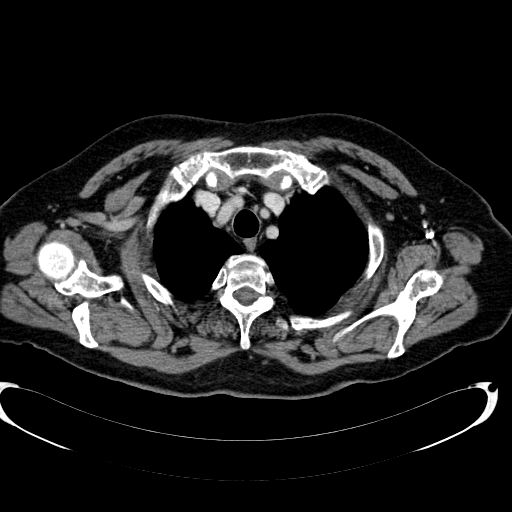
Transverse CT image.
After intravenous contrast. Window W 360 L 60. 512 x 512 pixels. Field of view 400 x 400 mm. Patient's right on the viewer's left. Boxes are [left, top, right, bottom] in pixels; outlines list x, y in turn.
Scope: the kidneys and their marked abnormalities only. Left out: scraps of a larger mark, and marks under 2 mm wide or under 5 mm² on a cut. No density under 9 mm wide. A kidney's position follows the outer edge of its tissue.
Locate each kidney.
The slice lies above the level of the kidneys, by about 27 cm; no kidney tissue is cut.
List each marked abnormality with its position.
None.